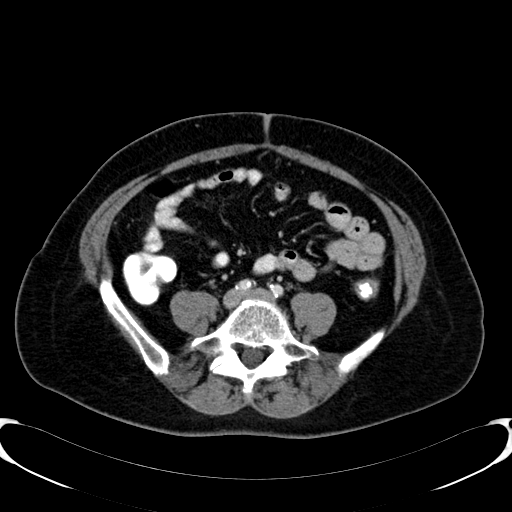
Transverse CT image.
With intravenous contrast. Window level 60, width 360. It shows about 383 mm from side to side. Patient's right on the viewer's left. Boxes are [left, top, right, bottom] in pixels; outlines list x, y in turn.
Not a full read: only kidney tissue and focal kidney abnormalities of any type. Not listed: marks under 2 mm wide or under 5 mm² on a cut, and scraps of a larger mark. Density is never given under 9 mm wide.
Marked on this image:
The slice lies below the level of the kidneys, by about 3 cm; no kidney tissue is cut.